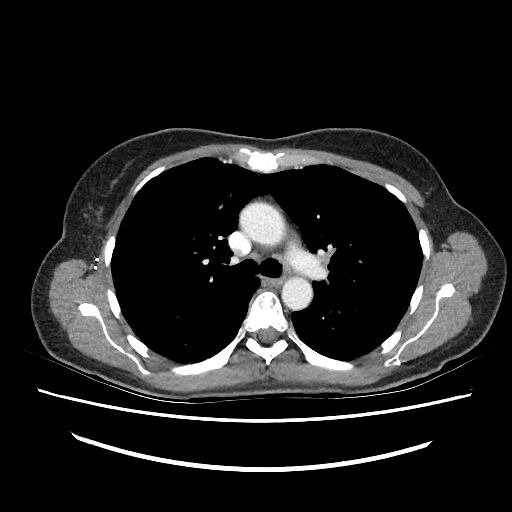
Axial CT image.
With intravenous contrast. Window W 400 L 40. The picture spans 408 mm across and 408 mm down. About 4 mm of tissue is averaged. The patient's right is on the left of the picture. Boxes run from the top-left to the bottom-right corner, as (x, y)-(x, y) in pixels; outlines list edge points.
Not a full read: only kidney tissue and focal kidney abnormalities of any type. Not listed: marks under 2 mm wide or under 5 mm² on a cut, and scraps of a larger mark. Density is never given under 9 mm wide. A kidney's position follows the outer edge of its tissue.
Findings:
This slice is roughly 17 cm above the level of the kidneys and shows no kidney.